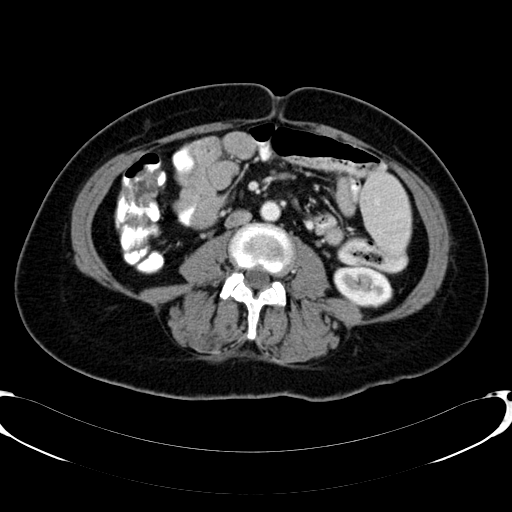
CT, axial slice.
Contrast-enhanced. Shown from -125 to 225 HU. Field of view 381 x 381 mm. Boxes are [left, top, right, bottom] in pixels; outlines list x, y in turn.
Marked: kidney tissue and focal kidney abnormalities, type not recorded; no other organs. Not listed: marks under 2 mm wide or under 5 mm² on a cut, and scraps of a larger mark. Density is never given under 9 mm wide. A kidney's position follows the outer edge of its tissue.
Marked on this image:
No right kidney on this image. Left kidney tissue: [332, 265, 394, 308], cut through its lower third.
No focal abnormality is marked in the left kidney on this image.